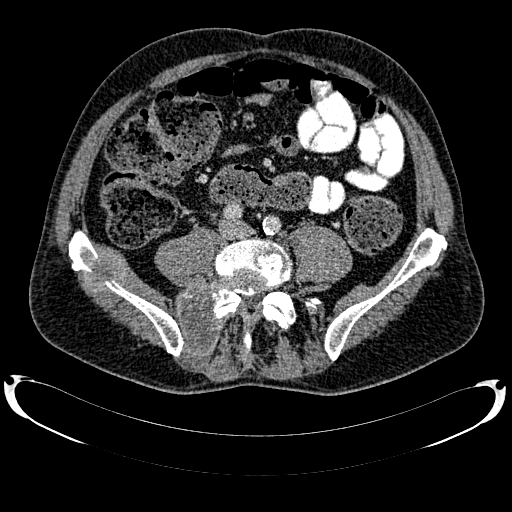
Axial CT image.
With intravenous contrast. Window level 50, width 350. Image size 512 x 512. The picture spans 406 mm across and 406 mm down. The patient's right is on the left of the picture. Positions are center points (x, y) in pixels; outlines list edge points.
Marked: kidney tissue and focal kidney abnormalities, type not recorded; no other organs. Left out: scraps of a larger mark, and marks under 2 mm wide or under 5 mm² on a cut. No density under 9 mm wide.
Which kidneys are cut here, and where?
This slice is about 3 cm below the level of the kidneys and shows no kidney.
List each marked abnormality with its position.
None.